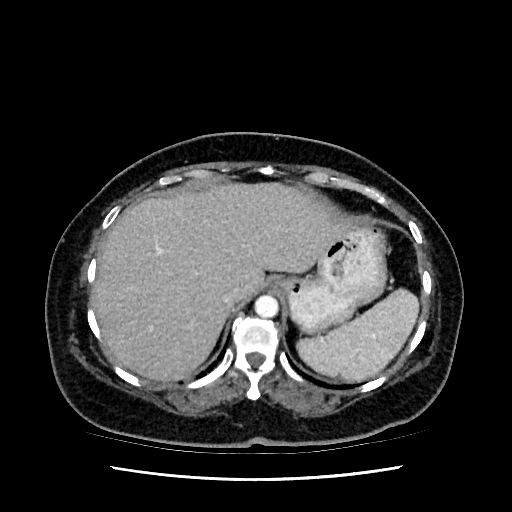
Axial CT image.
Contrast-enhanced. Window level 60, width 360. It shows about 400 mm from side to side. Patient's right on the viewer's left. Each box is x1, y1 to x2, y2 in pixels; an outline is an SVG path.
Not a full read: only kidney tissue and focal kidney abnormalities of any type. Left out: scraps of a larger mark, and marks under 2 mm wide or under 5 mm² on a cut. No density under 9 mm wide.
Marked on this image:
The slice lies above the level of the kidneys, by about 3 cm; no kidney tissue is cut.